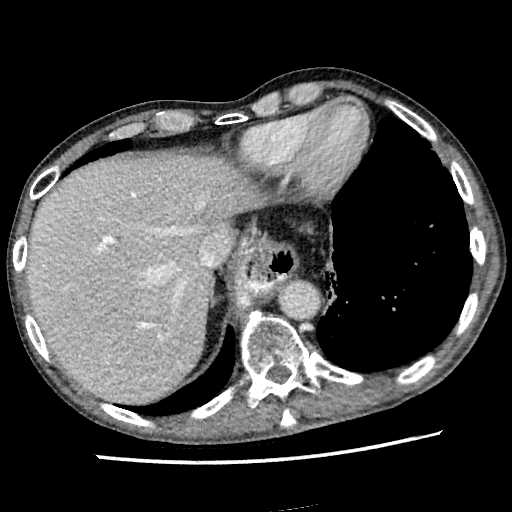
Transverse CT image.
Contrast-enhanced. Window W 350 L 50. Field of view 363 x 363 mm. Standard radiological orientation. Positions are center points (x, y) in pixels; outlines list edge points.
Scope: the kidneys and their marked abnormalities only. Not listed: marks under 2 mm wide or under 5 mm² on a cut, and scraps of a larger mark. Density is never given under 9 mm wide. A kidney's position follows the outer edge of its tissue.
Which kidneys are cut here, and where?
This slice is less than 3 cm above the level of the kidneys and shows no kidney.
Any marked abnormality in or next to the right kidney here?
No.
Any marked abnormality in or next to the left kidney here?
No.